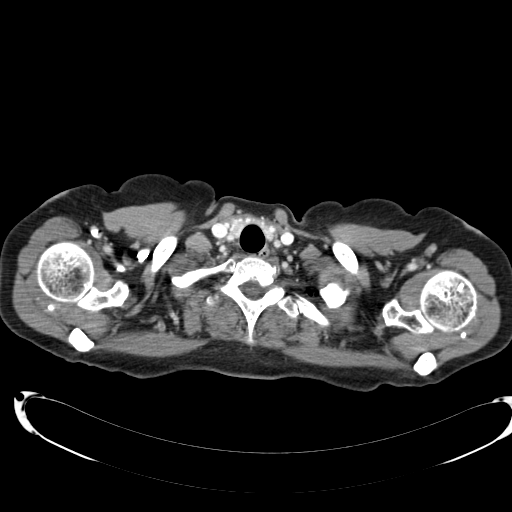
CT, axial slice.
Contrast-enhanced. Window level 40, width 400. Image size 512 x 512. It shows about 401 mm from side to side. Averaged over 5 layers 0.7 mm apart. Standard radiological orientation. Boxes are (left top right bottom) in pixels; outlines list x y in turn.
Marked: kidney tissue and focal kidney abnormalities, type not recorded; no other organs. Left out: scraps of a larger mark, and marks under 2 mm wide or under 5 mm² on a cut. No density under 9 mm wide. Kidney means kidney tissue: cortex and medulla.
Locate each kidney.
The slice lies above the level of the kidneys, by roughly 28 cm; no kidney tissue is cut.
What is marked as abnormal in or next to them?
None.